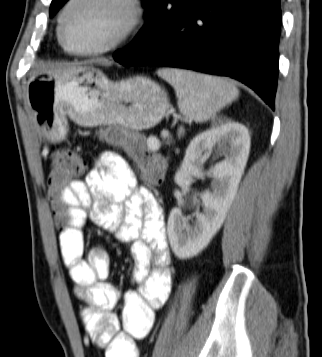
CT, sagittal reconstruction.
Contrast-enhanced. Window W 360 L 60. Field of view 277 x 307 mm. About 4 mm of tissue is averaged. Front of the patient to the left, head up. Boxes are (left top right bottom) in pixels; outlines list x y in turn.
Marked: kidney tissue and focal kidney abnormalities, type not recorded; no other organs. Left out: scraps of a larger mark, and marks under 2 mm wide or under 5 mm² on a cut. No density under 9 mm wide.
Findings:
The left renal parenchyma is at (165 118 252 262).
Left renal focal abnormality, at (211 117 227 128); seen only at its margin on this cut.